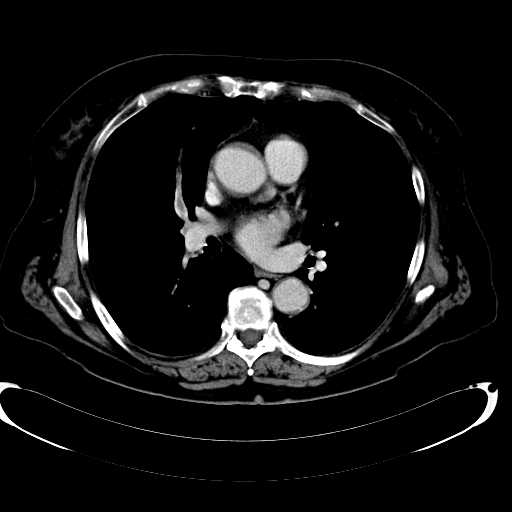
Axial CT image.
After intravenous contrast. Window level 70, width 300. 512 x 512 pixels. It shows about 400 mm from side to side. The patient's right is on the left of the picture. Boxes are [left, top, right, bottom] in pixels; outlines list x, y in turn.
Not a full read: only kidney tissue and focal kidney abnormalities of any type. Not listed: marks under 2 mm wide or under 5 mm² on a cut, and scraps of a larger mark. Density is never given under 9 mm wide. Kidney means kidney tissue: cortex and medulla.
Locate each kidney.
No kidney is on this slice, which lies about 14 cm above the level of the kidneys.
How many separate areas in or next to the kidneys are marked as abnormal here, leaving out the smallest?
None.